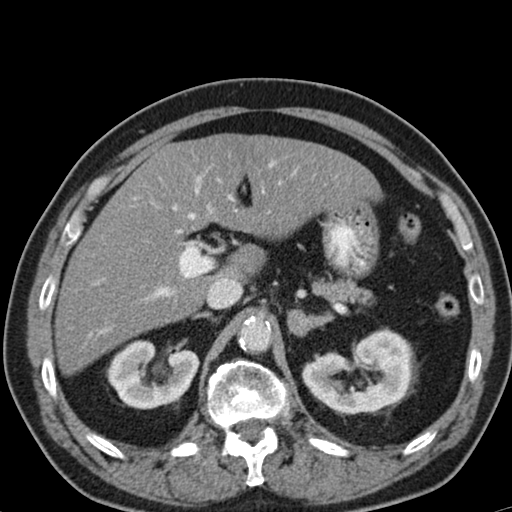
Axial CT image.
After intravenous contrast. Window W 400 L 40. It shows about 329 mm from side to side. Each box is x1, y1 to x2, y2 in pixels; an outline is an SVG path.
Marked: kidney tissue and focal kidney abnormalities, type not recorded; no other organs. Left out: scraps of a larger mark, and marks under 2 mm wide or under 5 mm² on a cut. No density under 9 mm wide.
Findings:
Right kidney tissue: x1=108 y1=340 x2=201 y2=411. The left renal parenchyma is at x1=301 y1=331 x2=411 y2=415; the slice crosses its upper pole.
No focal abnormality is marked in either kidney on this image.